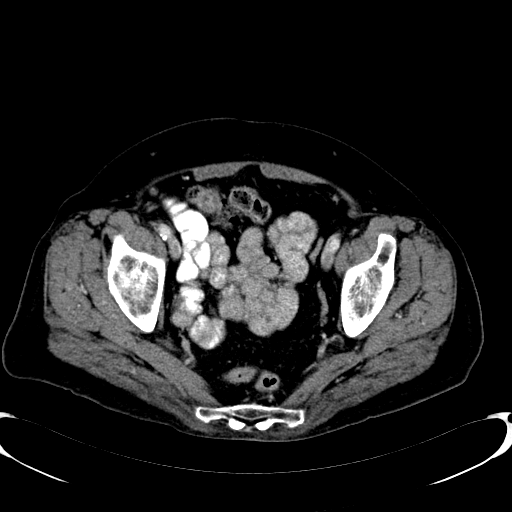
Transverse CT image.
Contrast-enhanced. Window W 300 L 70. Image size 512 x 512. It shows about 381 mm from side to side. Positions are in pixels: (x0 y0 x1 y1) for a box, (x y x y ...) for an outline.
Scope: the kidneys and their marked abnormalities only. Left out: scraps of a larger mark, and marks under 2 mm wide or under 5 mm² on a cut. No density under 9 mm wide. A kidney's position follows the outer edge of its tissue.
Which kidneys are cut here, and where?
No kidney is on this slice, which lies roughly 10 cm below the level of the kidney.
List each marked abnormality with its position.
None.